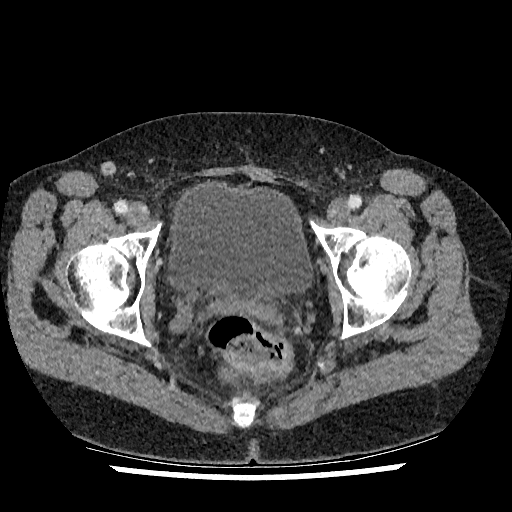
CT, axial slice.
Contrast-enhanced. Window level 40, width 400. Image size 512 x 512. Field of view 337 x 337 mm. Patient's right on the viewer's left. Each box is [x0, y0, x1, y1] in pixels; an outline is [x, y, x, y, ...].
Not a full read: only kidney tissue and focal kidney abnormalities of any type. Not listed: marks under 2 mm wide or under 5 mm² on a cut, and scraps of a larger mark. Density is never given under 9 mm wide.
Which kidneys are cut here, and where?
No kidney is on this slice, which lies about 17 cm below the level of the kidneys.
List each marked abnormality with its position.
None.